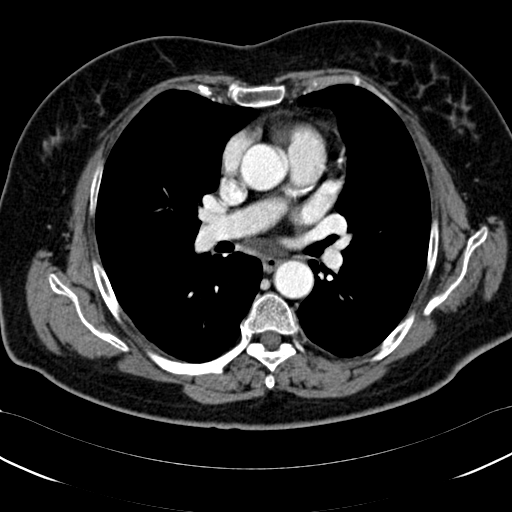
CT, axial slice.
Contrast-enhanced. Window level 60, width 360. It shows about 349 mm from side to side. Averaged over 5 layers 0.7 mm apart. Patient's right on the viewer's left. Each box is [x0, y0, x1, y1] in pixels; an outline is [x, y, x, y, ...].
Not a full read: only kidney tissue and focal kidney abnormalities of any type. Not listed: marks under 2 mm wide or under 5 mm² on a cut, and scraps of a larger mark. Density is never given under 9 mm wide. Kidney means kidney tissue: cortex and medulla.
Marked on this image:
The slice lies above the level of the kidneys, by roughly 11 cm; no kidney tissue is cut.